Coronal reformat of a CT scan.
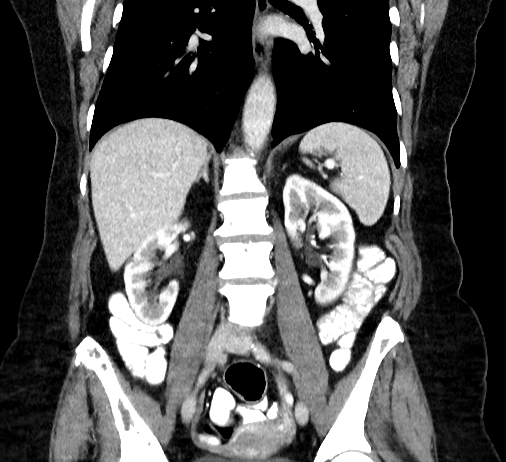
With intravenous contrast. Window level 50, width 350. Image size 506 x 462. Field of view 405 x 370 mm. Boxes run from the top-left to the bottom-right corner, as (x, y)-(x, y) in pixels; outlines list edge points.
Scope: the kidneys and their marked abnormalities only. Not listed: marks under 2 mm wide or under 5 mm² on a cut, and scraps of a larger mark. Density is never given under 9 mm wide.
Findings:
Right kidney tissue: outline (181, 222) (187, 222) (188, 227) (180, 232) (174, 242) (168, 248) (157, 253) (153, 259) (153, 265) (149, 272) (149, 287) (147, 289) (147, 291) (157, 299) (160, 293) (170, 281) (176, 282) (178, 285) (178, 296) (176, 298) (175, 304) (169, 316) (158, 327) (152, 327) (146, 325) (137, 318) (136, 313) (128, 300) (124, 280) (125, 266) (133, 260) (133, 256) (144, 241) (163, 228). Left kidney tissue: outline (291, 175) (299, 175) (314, 182) (339, 199) (348, 210) (352, 221) (355, 244) (350, 275) (347, 283) (339, 296) (327, 304) (319, 303) (317, 301) (315, 291) (321, 282) (329, 276) (329, 271) (331, 268) (330, 257) (333, 253) (333, 252) (330, 249) (330, 245) (333, 242) (333, 240) (329, 238) (323, 239) (319, 236) (315, 224) (310, 221) (314, 212) (314, 210) (312, 208) (308, 211) (305, 219) (301, 223) (296, 233) (296, 236) (292, 237) (289, 234) (285, 226) (284, 219) (285, 209) (283, 201) (283, 190) (288, 177).
| Finding | Site and notes | Size | Density | Location |
|---|---|---|---|---|
| abnormality, right kidney | smaller than 5 mm in this plane | - | - | (127, 258)-(134, 264) |
The left kidney shows no marked abnormality here.